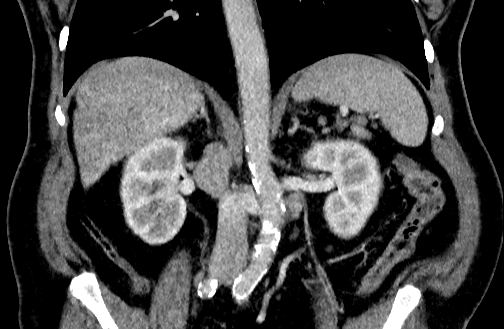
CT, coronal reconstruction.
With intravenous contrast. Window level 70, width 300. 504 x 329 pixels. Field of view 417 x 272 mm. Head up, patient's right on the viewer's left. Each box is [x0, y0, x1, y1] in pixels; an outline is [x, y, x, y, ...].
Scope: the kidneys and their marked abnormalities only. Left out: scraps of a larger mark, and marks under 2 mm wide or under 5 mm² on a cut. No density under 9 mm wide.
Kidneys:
Right kidney tissue: outline [162, 137, 171, 137, 178, 139, 184, 145, 183, 165, 177, 189, 179, 194, 185, 201, 186, 216, 178, 232, 169, 242, 154, 246, 147, 243, 133, 232, 125, 216, 121, 196, 121, 185, 123, 171, 126, 162, 136, 151, 144, 145, 155, 140, 158, 140]. Left kidney tissue: outline [324, 141, 352, 141, 364, 146, 377, 160, 379, 171, 382, 178, 382, 188, 378, 196, 376, 206, 367, 219, 364, 227, 358, 234, 350, 238, 340, 237, 333, 232, 326, 219, 326, 200, 331, 194, 335, 193, 338, 189, 337, 182, 332, 173, 329, 170, 316, 170, 304, 163, 305, 155, 312, 149, 314, 145, 316, 143].
No focal abnormality is marked in either kidney on this image.